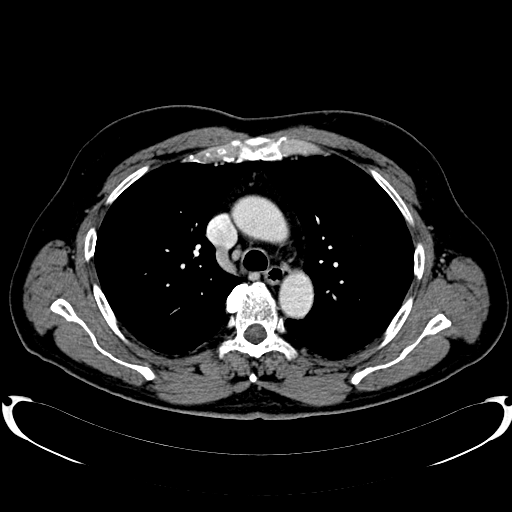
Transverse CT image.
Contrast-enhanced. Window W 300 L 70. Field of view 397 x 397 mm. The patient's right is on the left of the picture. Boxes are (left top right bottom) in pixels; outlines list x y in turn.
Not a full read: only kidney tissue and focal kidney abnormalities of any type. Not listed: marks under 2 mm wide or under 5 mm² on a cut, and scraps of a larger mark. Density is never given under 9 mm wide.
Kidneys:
No kidney is on this slice, which lies about 20 cm above the level of the kidneys.